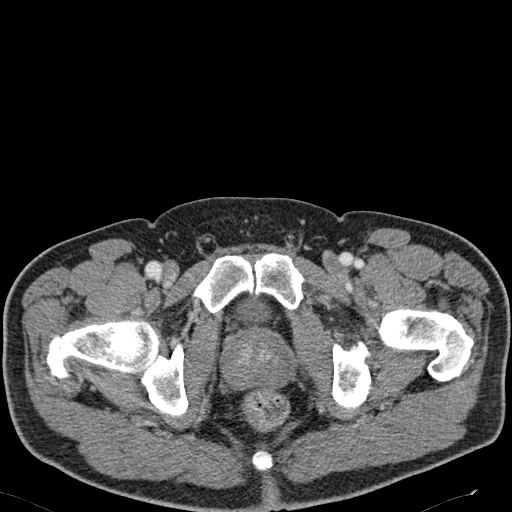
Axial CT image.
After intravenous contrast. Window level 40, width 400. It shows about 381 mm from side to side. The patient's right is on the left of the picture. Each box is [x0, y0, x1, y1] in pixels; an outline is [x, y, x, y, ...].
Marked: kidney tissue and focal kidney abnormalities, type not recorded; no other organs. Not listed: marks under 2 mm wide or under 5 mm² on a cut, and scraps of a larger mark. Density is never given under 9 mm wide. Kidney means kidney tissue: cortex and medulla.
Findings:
This slice is roughly 22 cm below the level of the kidneys and shows no kidney.